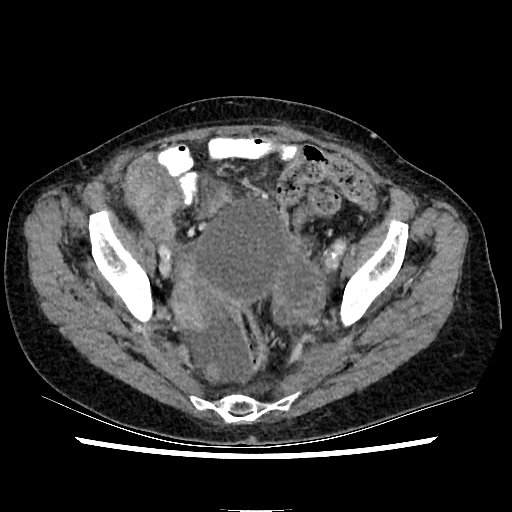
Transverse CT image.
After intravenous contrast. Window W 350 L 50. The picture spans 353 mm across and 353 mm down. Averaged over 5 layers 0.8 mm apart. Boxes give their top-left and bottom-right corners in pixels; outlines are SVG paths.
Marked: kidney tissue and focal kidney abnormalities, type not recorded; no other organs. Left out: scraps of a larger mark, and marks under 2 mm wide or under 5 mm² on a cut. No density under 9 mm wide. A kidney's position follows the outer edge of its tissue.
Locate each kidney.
No kidney is on this slice, which lies roughly 11 cm below the level of the kidneys.
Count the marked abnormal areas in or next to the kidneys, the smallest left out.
None.